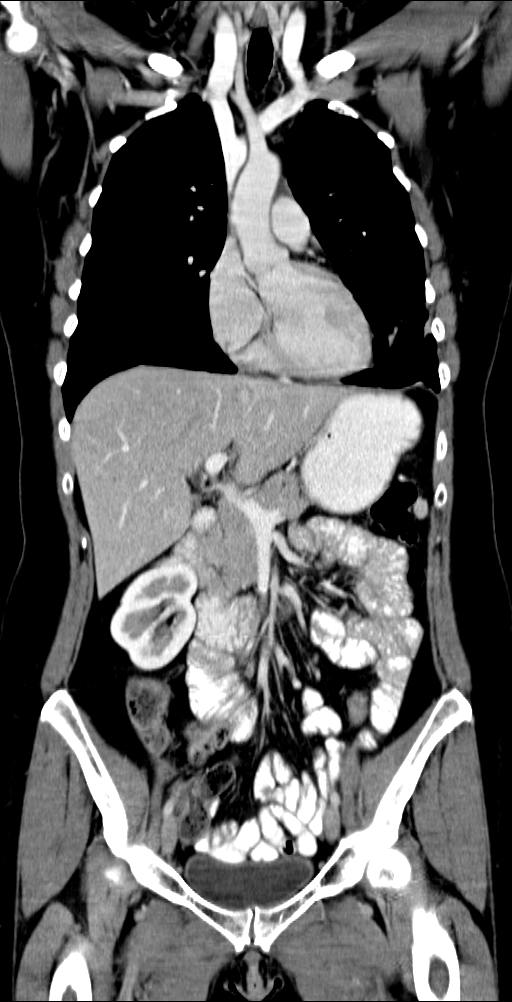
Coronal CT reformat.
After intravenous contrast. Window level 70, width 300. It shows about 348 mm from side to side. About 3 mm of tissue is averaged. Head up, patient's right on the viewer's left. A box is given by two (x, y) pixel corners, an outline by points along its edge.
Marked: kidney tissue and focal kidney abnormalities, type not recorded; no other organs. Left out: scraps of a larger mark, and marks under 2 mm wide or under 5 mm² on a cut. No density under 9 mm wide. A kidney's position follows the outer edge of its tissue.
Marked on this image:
The right renal parenchyma is at (108, 556)-(199, 673). No left kidney on this image.
No focal abnormality is marked in the right kidney on this image.